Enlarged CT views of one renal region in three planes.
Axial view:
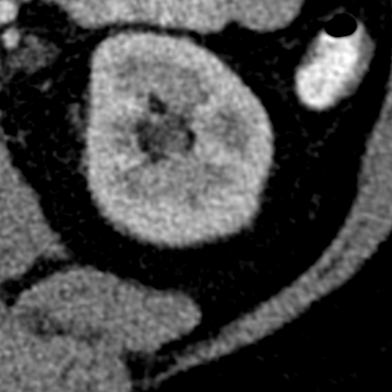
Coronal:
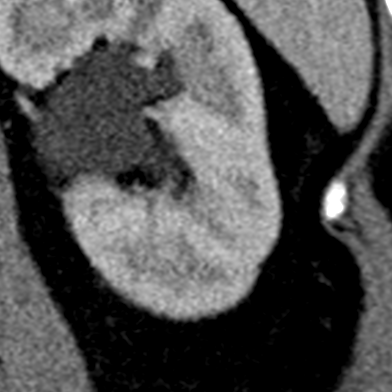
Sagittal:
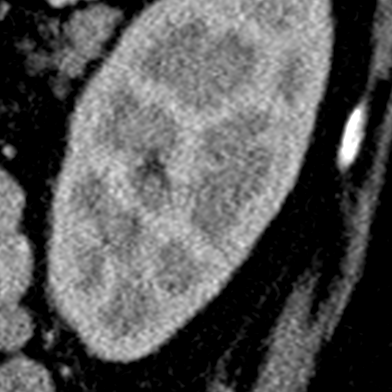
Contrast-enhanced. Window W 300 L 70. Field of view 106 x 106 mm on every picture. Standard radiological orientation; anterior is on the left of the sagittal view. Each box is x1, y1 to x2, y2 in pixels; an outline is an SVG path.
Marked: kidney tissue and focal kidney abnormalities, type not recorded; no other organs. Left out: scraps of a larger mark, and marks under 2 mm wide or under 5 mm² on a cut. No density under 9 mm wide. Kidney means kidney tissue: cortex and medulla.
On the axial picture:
The left renal parenchyma is at x1=82 y1=28 x2=276 y2=251, at the level of its lower third.
The left kidney shows no marked focal lesion here.
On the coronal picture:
The left renal parenchyma is at x1=0 y1=0 x2=286 y2=324 (partly outside the picture).
The left kidney shows no marked focal lesion here.
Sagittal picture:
The left renal parenchyma is at x1=44 y1=0 x2=338 y2=368.
The left kidney shows no marked focal lesion here.